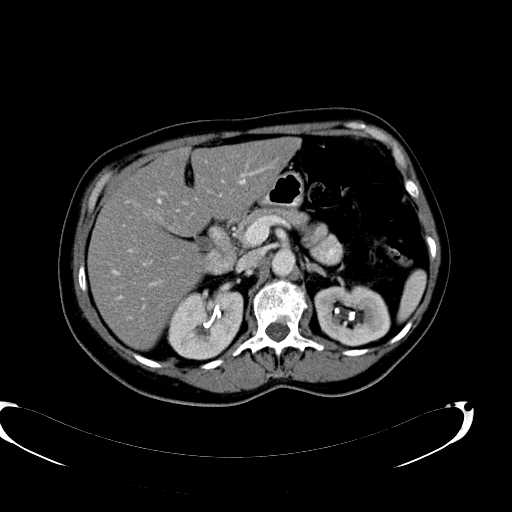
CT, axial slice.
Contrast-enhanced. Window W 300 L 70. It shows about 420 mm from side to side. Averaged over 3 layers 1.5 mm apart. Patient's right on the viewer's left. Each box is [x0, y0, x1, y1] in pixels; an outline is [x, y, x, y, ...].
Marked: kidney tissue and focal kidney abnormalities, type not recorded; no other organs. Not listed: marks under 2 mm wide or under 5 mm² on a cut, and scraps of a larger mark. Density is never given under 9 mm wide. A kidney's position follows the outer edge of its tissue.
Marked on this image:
The right renal parenchyma is at [168, 290, 245, 361]. Left kidney [313, 284, 392, 348].
No abnormality is recorded in either kidney on this cut.